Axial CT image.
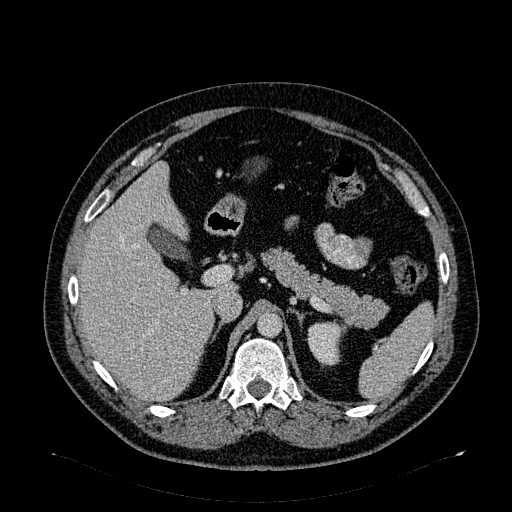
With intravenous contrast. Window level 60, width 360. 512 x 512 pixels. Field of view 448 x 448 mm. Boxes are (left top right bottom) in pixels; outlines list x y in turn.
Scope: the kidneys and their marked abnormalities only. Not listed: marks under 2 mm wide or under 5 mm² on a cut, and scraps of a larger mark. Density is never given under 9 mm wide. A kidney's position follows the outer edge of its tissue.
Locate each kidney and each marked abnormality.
No right kidney on this image. Left kidney tissue: outline (318 323 330 323 331 325 336 324 339 325 341 328 337 342 337 357 334 360 335 362 332 363 331 365 328 365 327 363 323 363 315 358 310 349 309 330 311 327 317 325); the slice crosses its upper third.
The left kidney shows no marked focal abnormality here.